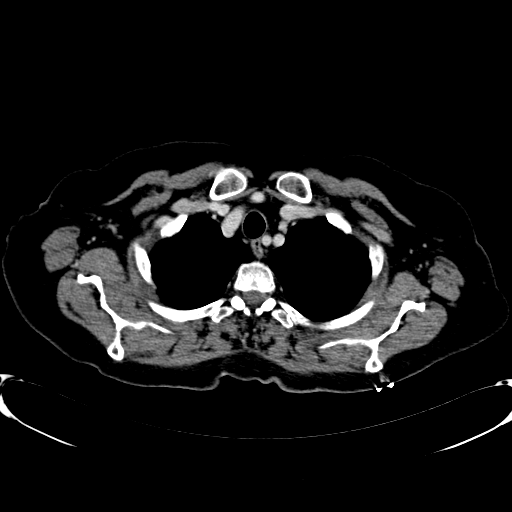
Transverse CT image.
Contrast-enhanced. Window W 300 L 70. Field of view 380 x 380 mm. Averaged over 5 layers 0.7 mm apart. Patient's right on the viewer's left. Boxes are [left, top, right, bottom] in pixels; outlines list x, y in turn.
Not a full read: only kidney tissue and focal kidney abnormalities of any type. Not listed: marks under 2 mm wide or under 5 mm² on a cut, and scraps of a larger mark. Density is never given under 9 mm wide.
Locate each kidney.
No kidney is on this slice, which lies roughly 27 cm above the level of the kidney.
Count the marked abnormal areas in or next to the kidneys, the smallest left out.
None.